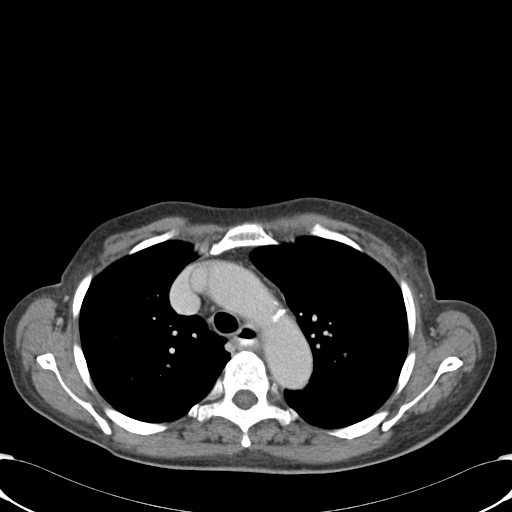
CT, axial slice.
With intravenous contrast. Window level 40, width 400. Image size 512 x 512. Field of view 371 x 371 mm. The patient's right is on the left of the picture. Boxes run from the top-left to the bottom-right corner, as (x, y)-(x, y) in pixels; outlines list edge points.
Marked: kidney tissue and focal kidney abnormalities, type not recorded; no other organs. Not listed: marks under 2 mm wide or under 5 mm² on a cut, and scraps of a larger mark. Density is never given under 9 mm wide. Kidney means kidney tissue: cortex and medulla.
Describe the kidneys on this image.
No kidney is on this slice, which lies about 22 cm above the level of the kidneys.